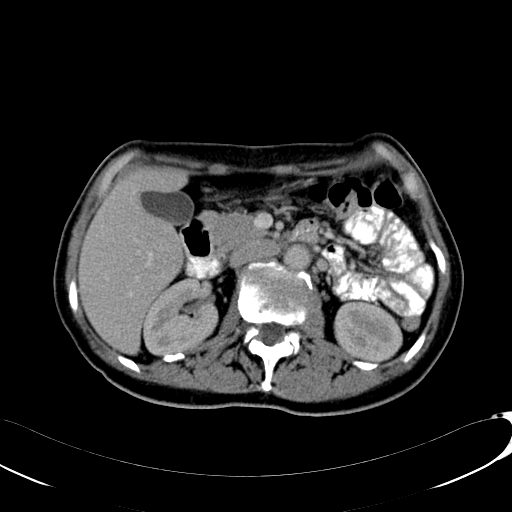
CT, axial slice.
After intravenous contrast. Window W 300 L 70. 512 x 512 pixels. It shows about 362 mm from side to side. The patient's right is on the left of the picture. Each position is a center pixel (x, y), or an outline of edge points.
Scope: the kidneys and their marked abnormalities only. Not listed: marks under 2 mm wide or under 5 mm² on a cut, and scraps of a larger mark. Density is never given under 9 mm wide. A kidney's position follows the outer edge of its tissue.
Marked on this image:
Right kidney tissue: outline (182, 280) (197, 280) (199, 281) (199, 285) (201, 288) (200, 297) (188, 303) (183, 308) (184, 312) (188, 316) (191, 317) (194, 314) (195, 310) (204, 303) (214, 303) (218, 310) (218, 324) (207, 339) (194, 349) (178, 354) (157, 356) (154, 355) (146, 346) (143, 337) (146, 318) (155, 301) (160, 298) (170, 287); the slice crosses its interpolar region. Left kidney tissue: outline (350, 302) (363, 302) (382, 307) (395, 318) (402, 332) (403, 344) (401, 346) (401, 344) (400, 347) (386, 361) (365, 361) (351, 354) (340, 344) (338, 344) (334, 332) (335, 317) (337, 316) (339, 308) (344, 304); the slice crosses its lower pole.
No abnormality is recorded in either kidney on this cut.